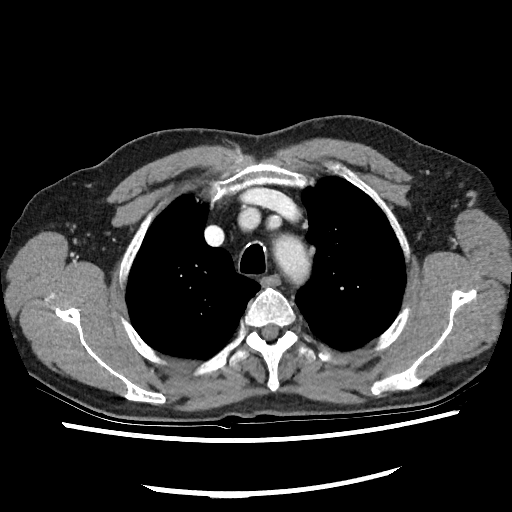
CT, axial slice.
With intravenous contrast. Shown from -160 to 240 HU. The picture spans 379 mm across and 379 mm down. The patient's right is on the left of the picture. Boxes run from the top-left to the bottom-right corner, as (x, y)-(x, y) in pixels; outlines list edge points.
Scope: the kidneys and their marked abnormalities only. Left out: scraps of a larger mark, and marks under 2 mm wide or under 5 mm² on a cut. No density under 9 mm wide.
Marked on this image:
This slice is roughly 23 cm above the level of the kidneys and shows no kidney.